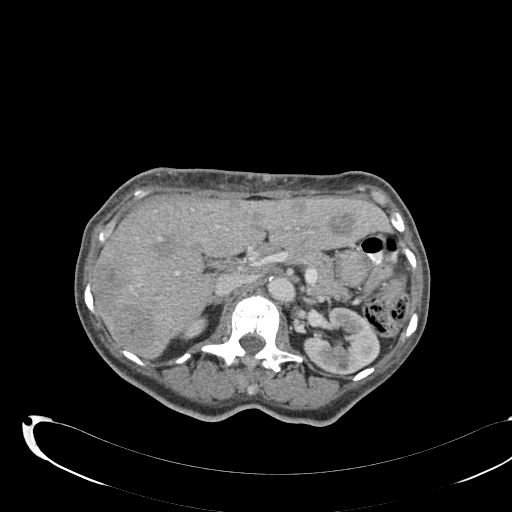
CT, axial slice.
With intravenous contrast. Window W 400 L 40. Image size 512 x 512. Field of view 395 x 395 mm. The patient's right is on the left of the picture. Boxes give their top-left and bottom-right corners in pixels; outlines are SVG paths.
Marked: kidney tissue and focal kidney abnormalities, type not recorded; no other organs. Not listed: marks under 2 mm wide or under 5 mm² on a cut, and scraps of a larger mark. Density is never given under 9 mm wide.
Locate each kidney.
The right renal parenchyma is at x1=183 y1=316 x2=208 y2=339, at the level of its upper pole. Left kidney x1=304 y1=306 x2=381 y2=376, at the level of its interpolar region.
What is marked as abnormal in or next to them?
8 by 5 mm lesion of the left kidney, posterior part, at x1=337 y1=362 x2=349 y2=371.
The right kidney shows no marked lesion here.